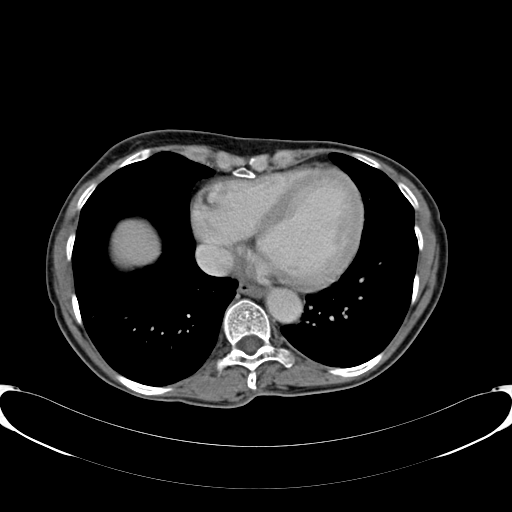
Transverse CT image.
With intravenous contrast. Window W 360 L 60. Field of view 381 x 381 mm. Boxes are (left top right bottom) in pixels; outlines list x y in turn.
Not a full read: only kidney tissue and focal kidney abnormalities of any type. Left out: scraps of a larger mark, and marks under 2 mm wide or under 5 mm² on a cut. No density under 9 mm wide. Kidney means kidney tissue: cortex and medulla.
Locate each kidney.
This slice is roughly 6 cm above the level of the kidneys and shows no kidney.
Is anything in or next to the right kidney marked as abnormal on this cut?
No.
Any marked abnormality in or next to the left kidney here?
No.